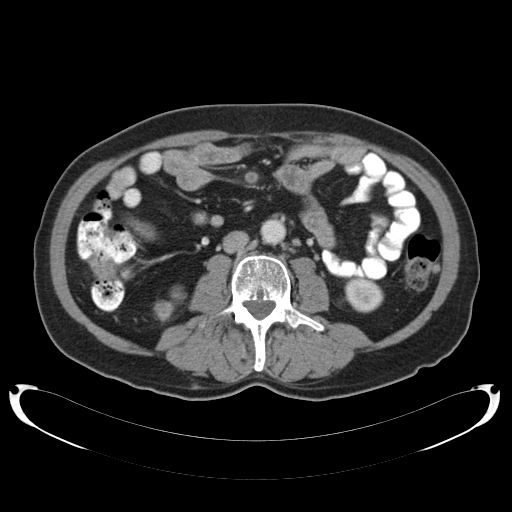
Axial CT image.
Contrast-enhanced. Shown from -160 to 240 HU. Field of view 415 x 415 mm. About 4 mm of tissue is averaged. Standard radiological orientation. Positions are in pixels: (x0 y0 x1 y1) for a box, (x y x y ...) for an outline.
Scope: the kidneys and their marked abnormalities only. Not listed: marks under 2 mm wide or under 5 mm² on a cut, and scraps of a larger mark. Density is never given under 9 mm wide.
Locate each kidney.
The right renal parenchyma is at (172 288 182 300). Left kidney tissue: (343 277 386 314), at the level of its lower third.
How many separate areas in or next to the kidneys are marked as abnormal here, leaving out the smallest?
None.
No focal lesion is recorded in either kidney on this cut.